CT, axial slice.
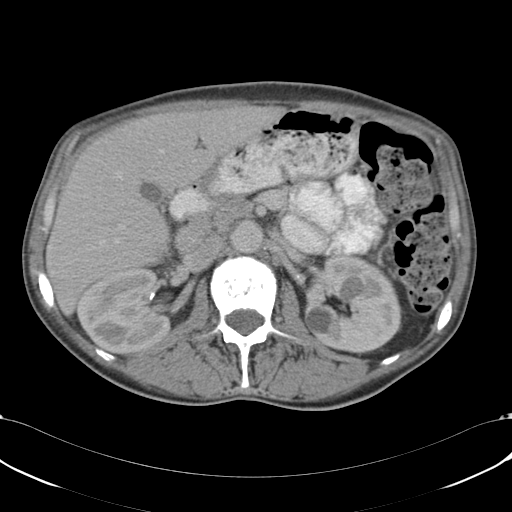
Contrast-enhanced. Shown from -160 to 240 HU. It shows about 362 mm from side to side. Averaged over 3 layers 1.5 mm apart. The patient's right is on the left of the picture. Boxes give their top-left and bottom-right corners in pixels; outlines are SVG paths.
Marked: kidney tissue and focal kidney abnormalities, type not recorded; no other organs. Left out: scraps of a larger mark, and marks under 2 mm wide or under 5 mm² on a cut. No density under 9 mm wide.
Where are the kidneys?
Right kidney tissue: x1=76 y1=267 x2=172 y2=355; the slice crosses its mid portion. Left kidney tissue: outline M333 257L352 258L369 263L370 265L376 267L386 276L395 292L401 309V317L398 328L394 336L387 343L373 352H345L323 344L316 339L311 333L312 330H315L325 333L328 331V326L331 322L330 315L327 312L316 309L312 311L307 317L306 308L308 299V288L316 276L324 271L326 261Z, at the level of its mid portion.
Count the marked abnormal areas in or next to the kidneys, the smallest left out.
Three.
- The right kidney has an abnormality of 14 mm, posterior part, at x1=104 y1=325 x2=125 y2=338.
- 19 mm abnormality of the left kidney, medial part, at x1=304 y1=308 x2=332 y2=334; average density 5 HU, near water density.
- Abnormality of the left kidney, anterior part, 13 mm, at x1=343 y1=278 x2=362 y2=298; attenuation near 40 HU, lower than the kidney tissue beside it (about 85 HU).